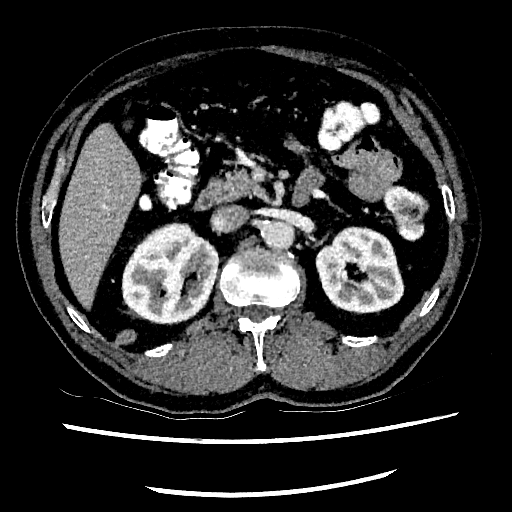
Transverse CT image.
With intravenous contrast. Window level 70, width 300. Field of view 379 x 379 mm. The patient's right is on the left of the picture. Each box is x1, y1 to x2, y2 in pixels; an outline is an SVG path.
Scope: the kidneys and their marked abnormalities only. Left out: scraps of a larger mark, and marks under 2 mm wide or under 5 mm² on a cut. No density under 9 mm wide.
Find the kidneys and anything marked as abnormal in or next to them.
Right kidney tissue: x1=121 y1=222 x2=220 y2=326. Left kidney x1=314 y1=225 x2=406 y2=315.
No focal abnormality is recorded in the left kidney on this cut.